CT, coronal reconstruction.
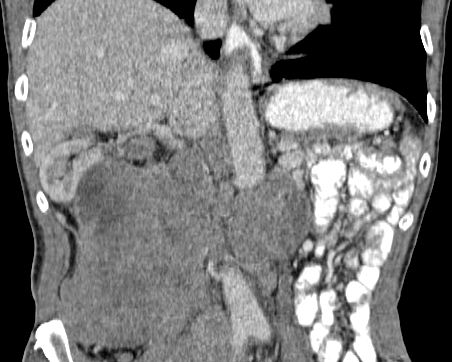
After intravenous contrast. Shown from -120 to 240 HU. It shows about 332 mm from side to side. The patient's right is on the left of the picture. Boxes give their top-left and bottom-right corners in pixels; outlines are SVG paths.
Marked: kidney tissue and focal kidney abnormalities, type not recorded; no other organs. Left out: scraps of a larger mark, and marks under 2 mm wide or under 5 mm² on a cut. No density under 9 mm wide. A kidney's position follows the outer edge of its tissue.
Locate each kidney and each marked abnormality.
Right kidney x1=36 y1=125 x2=109 y2=204. The left kidney is not seen on this cut.
No focal abnormality is marked in the right kidney on this image.